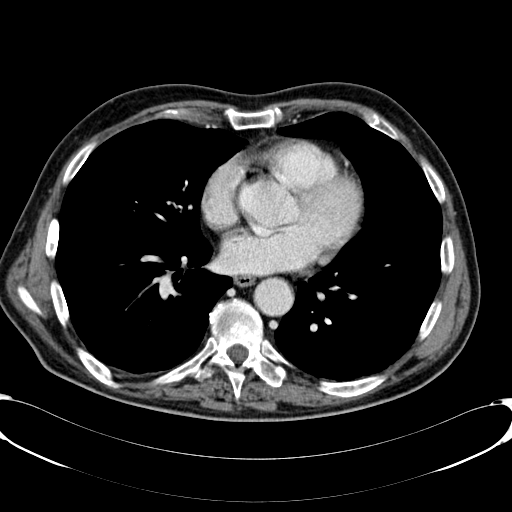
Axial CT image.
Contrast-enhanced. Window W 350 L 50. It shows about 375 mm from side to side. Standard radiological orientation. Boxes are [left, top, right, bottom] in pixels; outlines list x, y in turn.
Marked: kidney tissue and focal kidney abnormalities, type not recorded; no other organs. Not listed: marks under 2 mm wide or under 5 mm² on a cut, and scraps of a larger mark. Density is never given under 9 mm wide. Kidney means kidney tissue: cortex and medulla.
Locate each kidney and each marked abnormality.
This slice is about 11 cm above the level of the kidneys and shows no kidney.